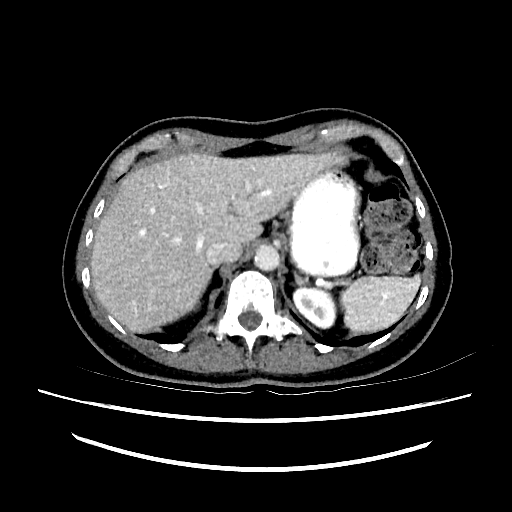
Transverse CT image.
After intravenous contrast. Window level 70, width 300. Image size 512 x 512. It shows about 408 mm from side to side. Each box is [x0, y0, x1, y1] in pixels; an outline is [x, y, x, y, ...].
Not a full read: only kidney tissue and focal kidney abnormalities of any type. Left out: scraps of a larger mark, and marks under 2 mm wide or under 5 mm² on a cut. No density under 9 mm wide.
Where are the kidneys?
The right kidney ends at about this level. The left renal parenchyma is at [291, 287, 337, 329], at the level of its upper third.
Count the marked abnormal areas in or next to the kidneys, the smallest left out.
None.
No focal abnormality is marked in the left kidney on this image.